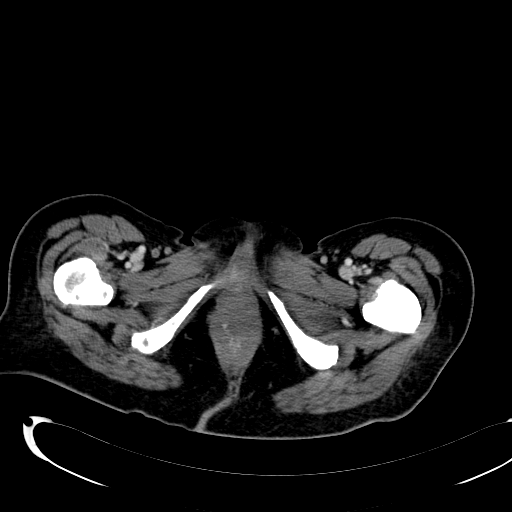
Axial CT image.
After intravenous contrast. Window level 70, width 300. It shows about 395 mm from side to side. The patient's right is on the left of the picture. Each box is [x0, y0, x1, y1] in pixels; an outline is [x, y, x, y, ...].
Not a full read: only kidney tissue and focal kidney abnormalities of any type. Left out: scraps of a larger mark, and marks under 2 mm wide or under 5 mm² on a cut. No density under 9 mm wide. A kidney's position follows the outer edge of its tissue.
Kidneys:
This slice is about 19 cm below the level of the kidneys and shows no kidney.